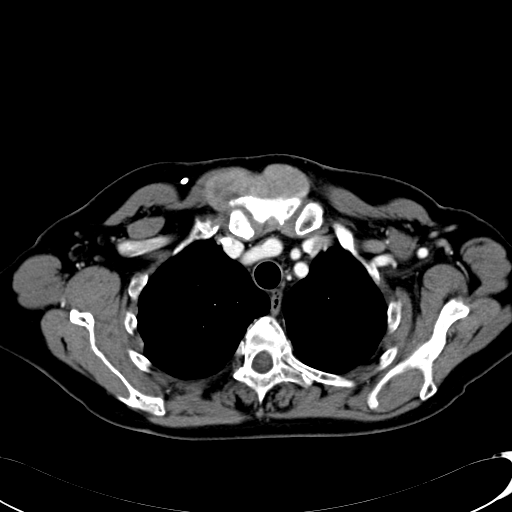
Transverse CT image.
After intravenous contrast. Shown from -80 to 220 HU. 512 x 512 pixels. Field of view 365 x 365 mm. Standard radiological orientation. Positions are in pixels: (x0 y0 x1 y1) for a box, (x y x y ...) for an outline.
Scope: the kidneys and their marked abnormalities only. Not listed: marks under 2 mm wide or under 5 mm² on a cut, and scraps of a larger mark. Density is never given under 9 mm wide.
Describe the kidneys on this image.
This slice is about 20 cm above the level of the kidneys and shows no kidney.